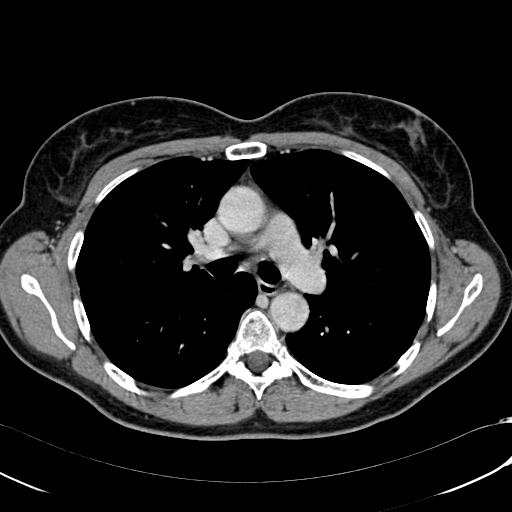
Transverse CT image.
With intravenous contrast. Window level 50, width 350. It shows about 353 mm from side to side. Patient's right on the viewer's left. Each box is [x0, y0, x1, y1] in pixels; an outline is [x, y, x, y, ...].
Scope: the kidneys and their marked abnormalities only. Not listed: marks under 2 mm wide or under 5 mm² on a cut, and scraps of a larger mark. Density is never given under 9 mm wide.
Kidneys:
This slice is roughly 16 cm above the level of the kidneys and shows no kidney.